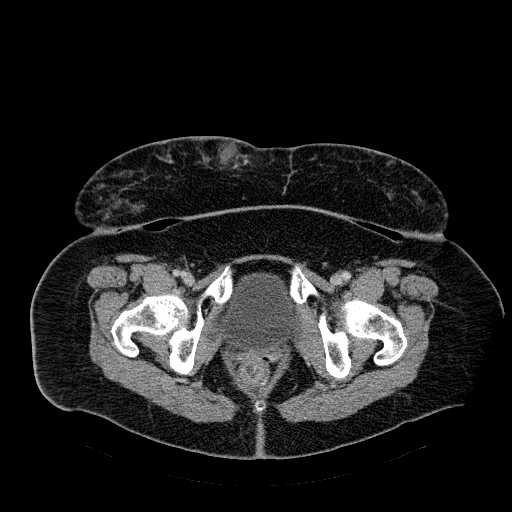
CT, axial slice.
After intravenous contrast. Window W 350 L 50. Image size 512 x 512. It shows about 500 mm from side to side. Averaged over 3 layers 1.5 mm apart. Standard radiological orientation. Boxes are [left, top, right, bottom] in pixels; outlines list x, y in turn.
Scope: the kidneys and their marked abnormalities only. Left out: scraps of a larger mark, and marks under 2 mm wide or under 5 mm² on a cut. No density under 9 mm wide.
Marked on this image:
No kidney is on this slice, which lies roughly 23 cm below the level of the kidneys.